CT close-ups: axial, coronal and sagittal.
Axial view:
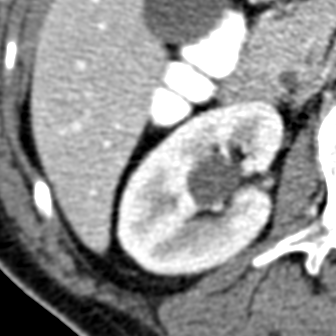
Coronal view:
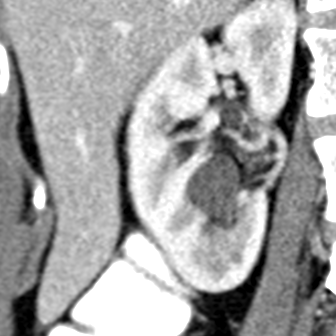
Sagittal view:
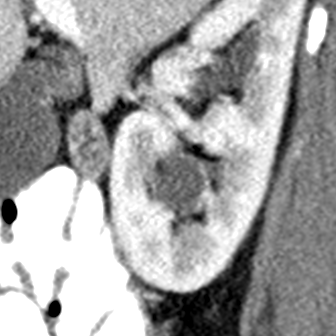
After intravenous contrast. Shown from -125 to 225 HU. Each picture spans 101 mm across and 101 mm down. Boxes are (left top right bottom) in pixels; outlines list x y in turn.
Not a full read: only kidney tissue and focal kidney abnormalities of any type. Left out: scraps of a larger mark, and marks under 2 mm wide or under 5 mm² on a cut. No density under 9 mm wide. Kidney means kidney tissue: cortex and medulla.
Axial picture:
Right kidney tissue: outline (248 102 267 104 282 117 282 141 273 159 263 169 250 169 246 165 247 151 245 149 214 149 209 155 202 156 193 163 187 176 187 188 198 206 197 215 202 218 206 218 213 212 223 209 241 190 263 190 269 204 269 212 262 227 247 246 221 264 186 275 163 274 146 269 127 254 119 237 121 201 128 188 128 184 134 178 142 163 168 137 186 123 201 117 213 109).
- Abnormality of the right kidney, 17 x 16 mm, outline (204 155 224 155 231 159 243 173 242 181 233 197 223 204 199 207 193 201 187 190 186 178 193 161); about 20 HU inside, lower than the kidney tissue beside it (about 155 HU).
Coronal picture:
Right kidney tissue: in two parts, outline (196 41 204 42 210 49 214 50 215 87 205 107 199 113 184 121 181 124 181 129 174 136 174 141 179 154 192 167 192 174 185 188 185 197 203 213 208 223 212 226 220 226 227 222 242 193 261 192 266 198 263 243 243 282 235 289 227 292 197 290 183 281 156 245 142 219 132 193 129 133 131 118 138 99 164 60 174 50) and outline (253 0 284 0 292 2 297 12 296 41 290 76 290 88 281 108 263 131 260 131 254 120 247 90 235 72 222 36 226 26 247 3).
Abnormality of the right kidney, medial part, 18 x 16 mm, outline (217 156 227 157 232 161 239 172 242 187 239 194 226 200 215 210 203 213 187 202 185 199 185 187 193 172).
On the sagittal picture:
Right kidney tissue: outline (222 0 307 0 307 5 302 17 292 64 287 107 277 137 265 190 246 237 222 271 209 284 193 292 167 291 157 287 143 275 125 246 117 237 115 212 110 192 111 154 115 146 117 134 133 112 143 106 150 106 161 111 174 138 170 151 160 161 153 174 152 195 174 227 195 223 200 220 200 217 194 207 214 184 218 176 218 165 213 155 196 139 194 133 199 123 212 109 233 100 242 89 257 54 255 31 248 27 230 38 208 60 197 81 189 91 176 96 169 96 158 90 157 82 162 61 173 51 184 48 188 32).
16 x 15 mm abnormality of the right kidney, outline (177 160 185 160 197 165 206 183 205 194 194 206 185 211 170 209 157 197 155 190 155 177 166 165).
The abnormality at (184 153 245 209) (axial), (183 154 244 215) (coronal) and (153 158 208 213) (sagittal) is one and the same: right kidney, at the junction of the lower pole and interpolar region, 17 x 16 x 17 mm (transverse x AP x craniocaudal).